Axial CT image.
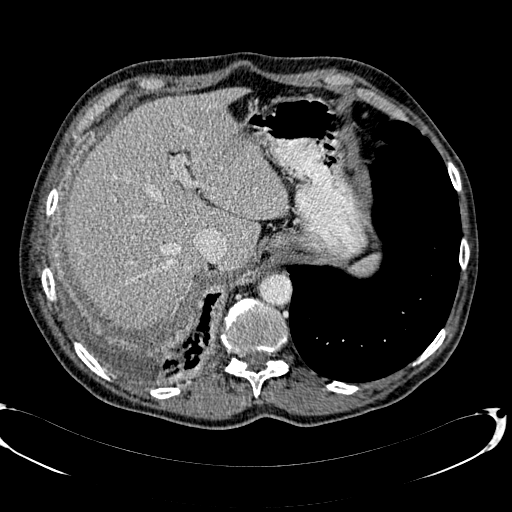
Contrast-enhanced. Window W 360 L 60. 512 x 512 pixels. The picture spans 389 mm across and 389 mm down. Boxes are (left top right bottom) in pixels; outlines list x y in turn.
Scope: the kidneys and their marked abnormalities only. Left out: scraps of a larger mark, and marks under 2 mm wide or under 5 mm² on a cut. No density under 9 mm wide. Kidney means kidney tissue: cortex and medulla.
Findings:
No kidney is on this slice, which lies about 3 cm above the level of the kidney.